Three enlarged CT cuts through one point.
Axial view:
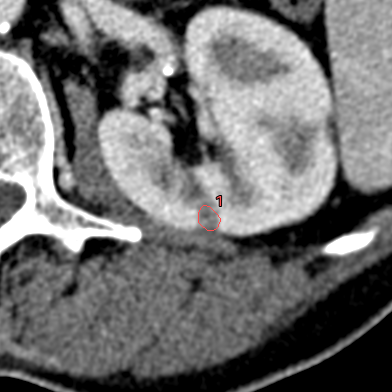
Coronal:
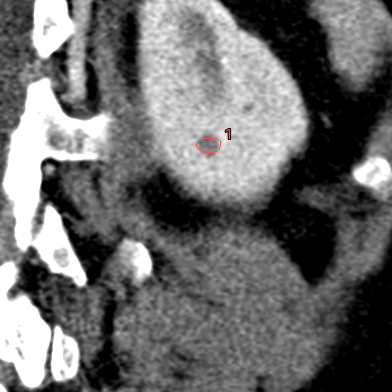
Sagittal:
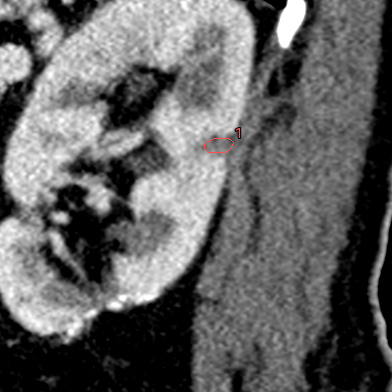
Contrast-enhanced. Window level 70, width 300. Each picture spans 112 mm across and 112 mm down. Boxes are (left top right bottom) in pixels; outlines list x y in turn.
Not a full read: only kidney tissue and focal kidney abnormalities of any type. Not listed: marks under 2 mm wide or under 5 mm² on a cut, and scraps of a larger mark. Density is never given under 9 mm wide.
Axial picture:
Left kidney tissue: (97 3 339 240), at the level of its interpolar region.
1. 7 x 5 mm focal abnormality of the left kidney, posterior part.
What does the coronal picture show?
Left kidney tissue: (136 0 312 206).
1. Focal abnormality of the left kidney, 6 x 4 mm.
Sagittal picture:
The left renal parenchyma is at (0 0 259 343).
1. 8 x 4 mm focal abnormality of the left kidney, posterior interpolar region.
The focal abnormality at (198 205 221 231) (axial), (196 138 221 153) (coronal) and (204 138 234 153) (sagittal) is one and the same: left kidney, posterior interpolar region, transverse 6 mm, AP 7 mm, craniocaudal 3 mm.